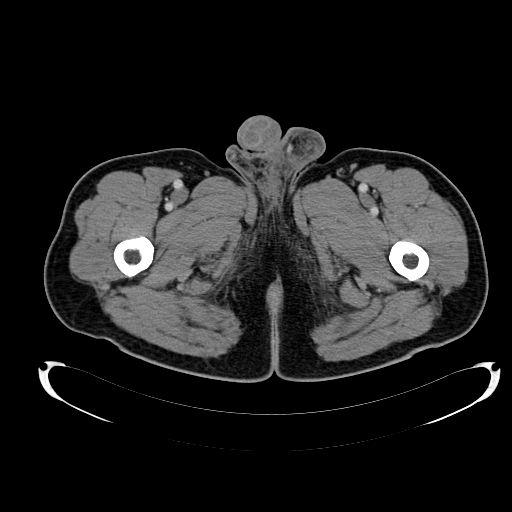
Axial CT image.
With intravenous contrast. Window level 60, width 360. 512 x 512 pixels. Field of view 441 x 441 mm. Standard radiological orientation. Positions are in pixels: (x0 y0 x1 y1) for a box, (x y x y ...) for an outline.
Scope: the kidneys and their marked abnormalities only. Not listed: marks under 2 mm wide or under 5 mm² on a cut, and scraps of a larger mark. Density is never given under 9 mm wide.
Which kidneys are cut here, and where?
This slice is about 25 cm below the level of the kidneys and shows no kidney.
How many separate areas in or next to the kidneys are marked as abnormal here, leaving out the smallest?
None.